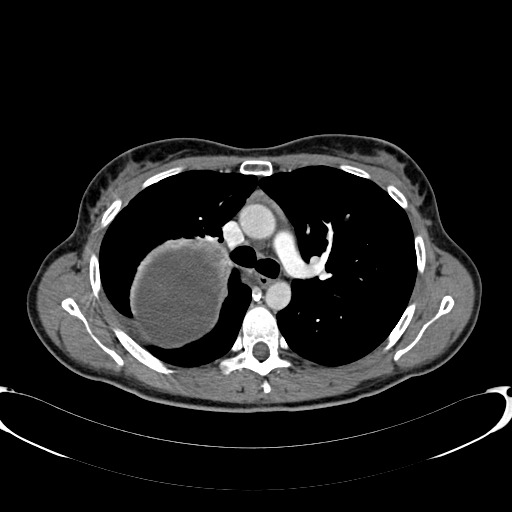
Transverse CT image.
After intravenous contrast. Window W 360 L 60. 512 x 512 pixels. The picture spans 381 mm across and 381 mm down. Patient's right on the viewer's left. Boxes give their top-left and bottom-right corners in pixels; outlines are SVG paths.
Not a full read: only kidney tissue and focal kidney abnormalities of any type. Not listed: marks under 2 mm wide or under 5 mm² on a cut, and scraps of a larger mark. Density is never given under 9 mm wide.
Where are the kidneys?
No kidney is on this slice, which lies about 16 cm above the level of the kidneys.
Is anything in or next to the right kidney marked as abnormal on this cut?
No.
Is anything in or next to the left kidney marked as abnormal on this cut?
No.